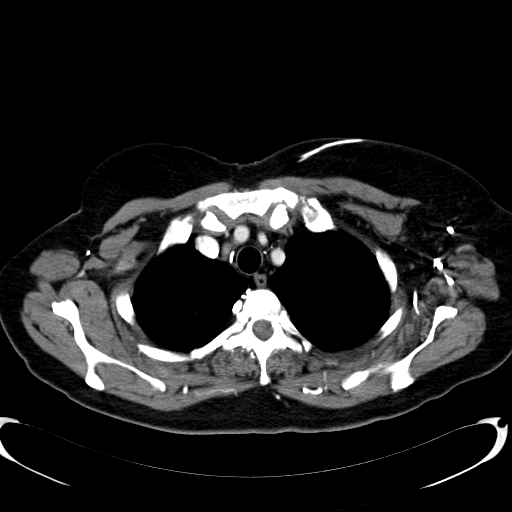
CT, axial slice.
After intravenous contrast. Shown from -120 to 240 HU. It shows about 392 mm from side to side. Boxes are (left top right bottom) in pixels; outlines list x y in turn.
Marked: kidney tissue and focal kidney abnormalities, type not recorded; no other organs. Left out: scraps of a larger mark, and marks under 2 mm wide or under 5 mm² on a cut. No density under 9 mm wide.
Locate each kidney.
This slice is about 25 cm above the level of the kidneys and shows no kidney.
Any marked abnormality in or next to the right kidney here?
No.
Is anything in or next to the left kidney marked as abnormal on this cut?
No.